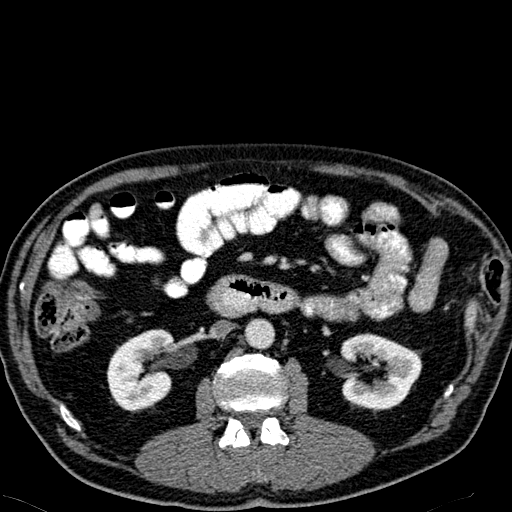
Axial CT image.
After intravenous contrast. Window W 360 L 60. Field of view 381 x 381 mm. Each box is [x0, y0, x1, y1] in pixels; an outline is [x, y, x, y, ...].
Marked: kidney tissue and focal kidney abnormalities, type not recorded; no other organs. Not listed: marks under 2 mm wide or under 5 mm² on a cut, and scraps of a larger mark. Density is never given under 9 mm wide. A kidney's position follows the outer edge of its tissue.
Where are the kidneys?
Right kidney tissue: outline [157, 329, 164, 330, 165, 332, 169, 333, 172, 336, 173, 344, 171, 347, 162, 349, 159, 353, 154, 353, 153, 355, 149, 355, 144, 358, 141, 364, 142, 371, 140, 376, 138, 377, 138, 379, 141, 380, 146, 376, 163, 372, 164, 374, 168, 375, 169, 379, 171, 380, 171, 390, 163, 399, 158, 400, 152, 406, 145, 407, 141, 410, 125, 410, 113, 398, 112, 391, 109, 388, 108, 367, 110, 365, 110, 360, 116, 354, 118, 349, 122, 345, 127, 343, 129, 340, 141, 335, 142, 333]. Left kidney tissue: outline [359, 335, 375, 335, 383, 337, 384, 339, 394, 341, 395, 343, 402, 345, 403, 347, 417, 353, 419, 358, 421, 359, 421, 372, 419, 373, 418, 379, 411, 387, 409, 394, 402, 402, 392, 407, 391, 409, 374, 410, 368, 409, 367, 407, 357, 406, 356, 404, 349, 402, 343, 394, 344, 383, 351, 376, 355, 376, 360, 382, 368, 384, 369, 386, 371, 386, 375, 380, 383, 380, 387, 377, 388, 365, 385, 361, 379, 360, 375, 356, 358, 356, 355, 360, 348, 360, 343, 355, 343, 353, 341, 352, 341, 347, 343, 346, 345, 341].
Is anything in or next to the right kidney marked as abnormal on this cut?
None to list on this cut.
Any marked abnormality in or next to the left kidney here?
No. No focal abnormality is marked in the left kidney on this image.